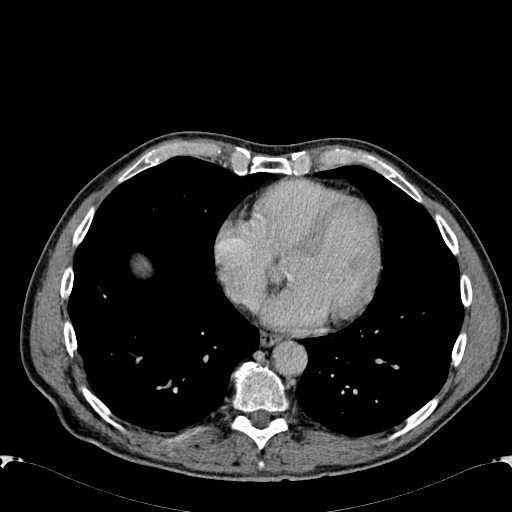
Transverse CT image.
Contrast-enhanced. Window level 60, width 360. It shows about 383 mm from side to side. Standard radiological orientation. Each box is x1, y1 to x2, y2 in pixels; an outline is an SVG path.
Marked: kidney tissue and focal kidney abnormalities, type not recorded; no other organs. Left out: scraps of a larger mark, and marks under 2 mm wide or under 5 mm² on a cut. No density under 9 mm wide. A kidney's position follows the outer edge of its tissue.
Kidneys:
This slice is roughly 7 cm above the level of the kidneys and shows no kidney.